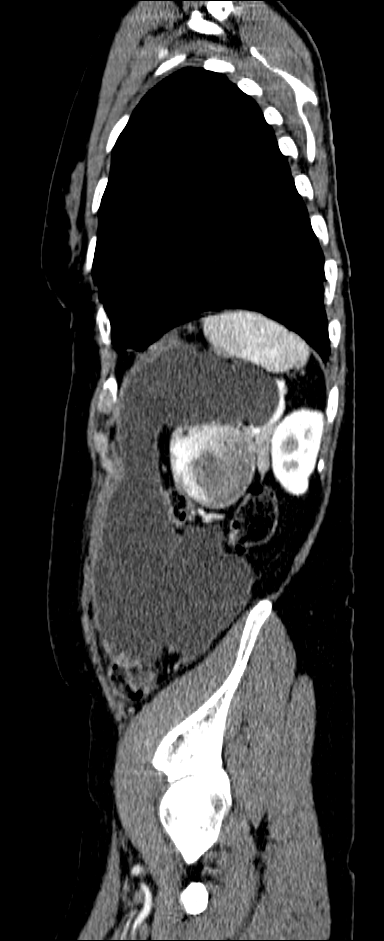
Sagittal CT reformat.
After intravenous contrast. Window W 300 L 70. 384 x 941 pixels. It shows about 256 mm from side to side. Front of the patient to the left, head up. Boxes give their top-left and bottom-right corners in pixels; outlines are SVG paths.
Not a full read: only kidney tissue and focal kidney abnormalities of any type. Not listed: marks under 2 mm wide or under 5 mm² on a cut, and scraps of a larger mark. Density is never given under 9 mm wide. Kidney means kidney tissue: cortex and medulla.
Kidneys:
Left kidney tissue: outline M298 410H313L321 415L322 441L319 449V454L315 460L313 471L307 481L306 488L303 493H291L280 483V481L277 479L273 471L271 444L274 433L280 425V423Z.
The left kidney shows no marked focal abnormality here.